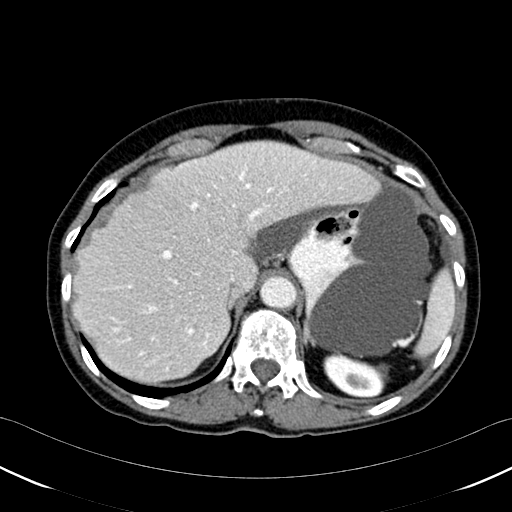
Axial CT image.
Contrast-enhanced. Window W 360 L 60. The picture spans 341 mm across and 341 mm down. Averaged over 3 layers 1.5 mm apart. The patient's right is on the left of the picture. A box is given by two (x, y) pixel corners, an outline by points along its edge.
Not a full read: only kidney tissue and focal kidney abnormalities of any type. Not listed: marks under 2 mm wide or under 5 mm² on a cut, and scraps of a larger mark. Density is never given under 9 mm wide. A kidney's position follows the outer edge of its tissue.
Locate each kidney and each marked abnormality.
No right kidney on this image. Left kidney tissue: outline (335, 356) (347, 357) (348, 359) (354, 360) (355, 362) (363, 363) (364, 365) (368, 365) (374, 368) (381, 375) (381, 379) (383, 380) (383, 389) (381, 390) (381, 392) (378, 395) (372, 397) (355, 397) (355, 395) (350, 395) (349, 393) (339, 389) (330, 380) (326, 372) (326, 360) (329, 357), cut through its upper pole.
No focal abnormality is marked in the left kidney on this image.